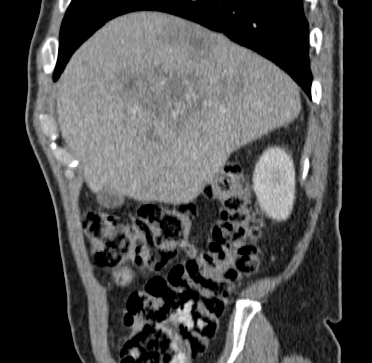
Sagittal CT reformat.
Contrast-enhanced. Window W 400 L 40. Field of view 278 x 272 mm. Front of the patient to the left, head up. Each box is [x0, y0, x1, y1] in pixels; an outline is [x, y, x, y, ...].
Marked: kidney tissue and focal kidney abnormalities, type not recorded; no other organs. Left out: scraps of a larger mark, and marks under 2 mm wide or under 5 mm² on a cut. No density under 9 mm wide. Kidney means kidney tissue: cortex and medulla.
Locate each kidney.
Right kidney [250, 146, 297, 221].
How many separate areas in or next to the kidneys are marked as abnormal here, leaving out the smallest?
None.
No focal abnormality is recorded in the right kidney on this cut.